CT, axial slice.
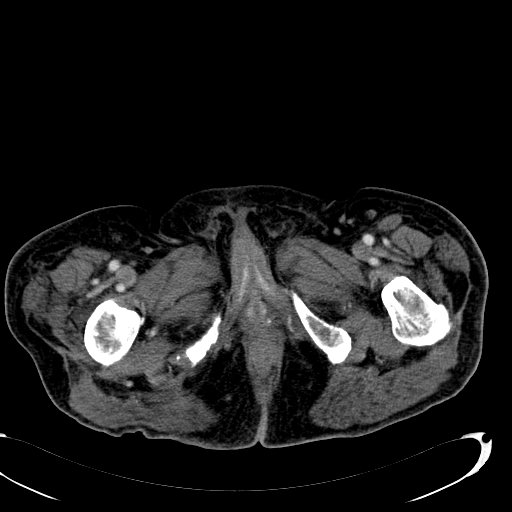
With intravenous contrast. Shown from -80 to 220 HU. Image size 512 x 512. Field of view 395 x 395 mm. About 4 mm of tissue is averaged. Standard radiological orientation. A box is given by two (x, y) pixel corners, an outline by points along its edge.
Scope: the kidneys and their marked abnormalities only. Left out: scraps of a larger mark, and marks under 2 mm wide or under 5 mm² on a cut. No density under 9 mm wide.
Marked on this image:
This slice is about 18 cm below the level of the kidneys and shows no kidney.